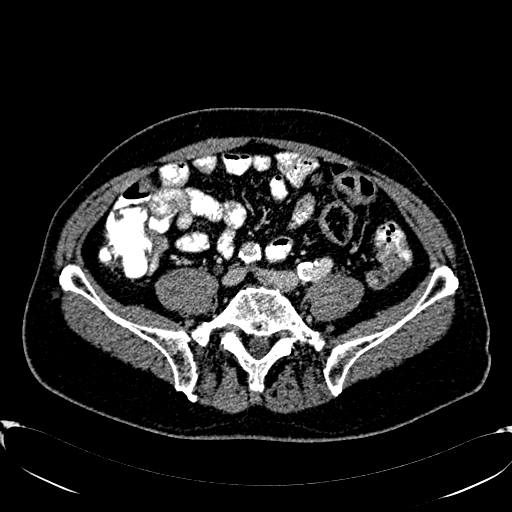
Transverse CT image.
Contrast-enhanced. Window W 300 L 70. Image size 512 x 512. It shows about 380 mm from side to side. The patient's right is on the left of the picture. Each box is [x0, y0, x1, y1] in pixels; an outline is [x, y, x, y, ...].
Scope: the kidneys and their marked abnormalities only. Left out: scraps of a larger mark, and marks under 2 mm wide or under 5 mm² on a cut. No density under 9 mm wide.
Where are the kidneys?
No kidney is on this slice, which lies about 6 cm below the level of the kidney.
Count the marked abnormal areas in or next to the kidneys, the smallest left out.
None.